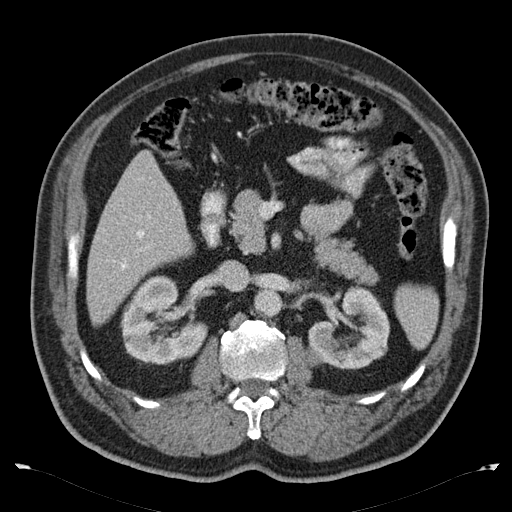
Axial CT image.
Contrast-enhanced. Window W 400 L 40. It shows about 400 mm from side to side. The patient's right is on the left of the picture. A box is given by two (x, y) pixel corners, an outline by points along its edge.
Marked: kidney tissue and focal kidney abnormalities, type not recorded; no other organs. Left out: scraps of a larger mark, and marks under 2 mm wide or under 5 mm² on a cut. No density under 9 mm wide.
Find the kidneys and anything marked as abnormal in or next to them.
Right kidney tissue: outline (153, 277) (163, 277) (171, 281) (177, 289) (178, 300) (169, 308) (154, 311) (148, 315) (148, 318) (153, 325) (151, 336) (156, 341) (158, 341) (163, 338) (177, 337) (186, 328) (192, 325) (203, 324) (206, 327) (206, 337) (201, 347) (193, 356) (183, 357) (167, 364) (156, 364) (140, 361) (128, 352) (125, 343) (128, 343) (130, 341) (132, 336) (130, 334) (126, 337) (123, 336) (124, 314) (130, 310) (132, 299) (140, 287), cut through its interpolar region. Left kidney tissue: outline (351, 289) (364, 289) (373, 294) (377, 298) (381, 308) (387, 316) (389, 324) (388, 346) (383, 347) (381, 350) (381, 351) (384, 355) (375, 360) (370, 365) (361, 368) (342, 368) (323, 362) (322, 354) (309, 346) (310, 344) (308, 337) (310, 330) (314, 325) (323, 322) (331, 322) (335, 325) (334, 337) (336, 341) (333, 341) (331, 343) (331, 349) (334, 352) (341, 345) (348, 347) (354, 347) (359, 343) (362, 339) (360, 329) (364, 323) (363, 321) (358, 317) (347, 317) (343, 313) (343, 299) (348, 291).
- The right kidney has a focal abnormality of 8 x 5 mm, anterolateral part, at (122, 301)-(132, 313).
- The right kidney has a focal abnormality of 8 x 5 mm, lateral part, at (123, 333)-(133, 344).
- Focal abnormality of the right kidney, at (151, 285)-(160, 292); seen only at its margin on this cut.
- Focal abnormality of the left kidney, posteromedial part, 16 x 15 mm, at (303, 346)-(324, 368); about 50 HU inside, hypodense to the adjacent parenchyma (100 HU).
- The left kidney has a focal abnormality of 9 x 7 mm, at (330, 340)-(341, 353).
- 6 x 5 mm focal abnormality of the left kidney, posterolateral part, at (380, 345)-(389, 354).